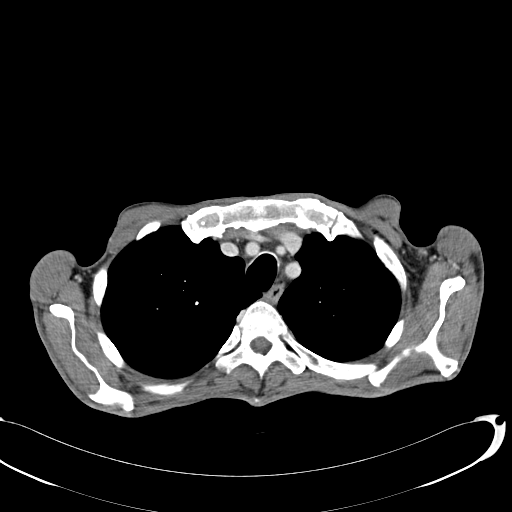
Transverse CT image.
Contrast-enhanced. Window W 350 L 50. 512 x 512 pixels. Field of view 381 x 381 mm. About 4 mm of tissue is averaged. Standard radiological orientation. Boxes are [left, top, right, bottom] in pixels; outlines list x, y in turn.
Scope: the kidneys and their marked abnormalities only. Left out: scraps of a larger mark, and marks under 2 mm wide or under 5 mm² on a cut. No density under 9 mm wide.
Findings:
This slice is roughly 27 cm above the level of the kidney and shows no kidney.